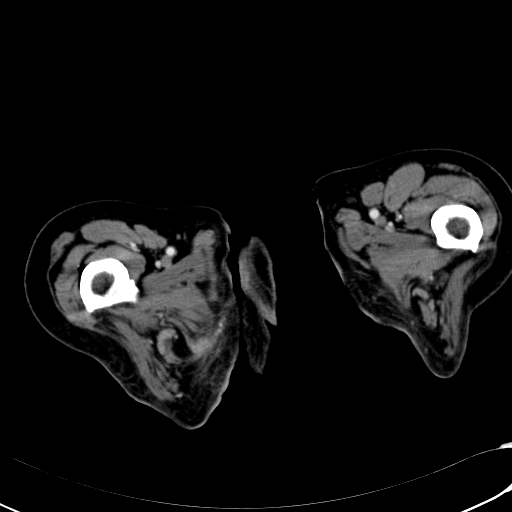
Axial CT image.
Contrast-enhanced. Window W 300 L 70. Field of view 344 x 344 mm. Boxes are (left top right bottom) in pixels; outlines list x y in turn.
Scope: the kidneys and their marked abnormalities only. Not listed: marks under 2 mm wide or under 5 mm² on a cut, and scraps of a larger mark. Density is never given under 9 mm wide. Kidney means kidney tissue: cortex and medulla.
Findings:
No kidney is on this slice, which lies about 24 cm below the level of the kidneys.